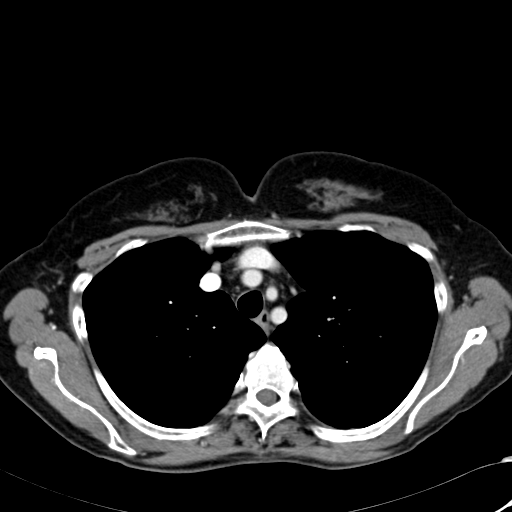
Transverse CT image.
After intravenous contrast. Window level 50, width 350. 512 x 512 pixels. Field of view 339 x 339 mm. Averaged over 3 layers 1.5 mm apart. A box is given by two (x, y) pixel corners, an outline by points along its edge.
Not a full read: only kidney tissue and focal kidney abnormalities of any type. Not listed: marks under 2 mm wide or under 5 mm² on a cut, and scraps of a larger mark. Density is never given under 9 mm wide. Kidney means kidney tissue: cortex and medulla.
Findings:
The slice lies above the level of the kidney, by roughly 21 cm; no kidney tissue is cut.